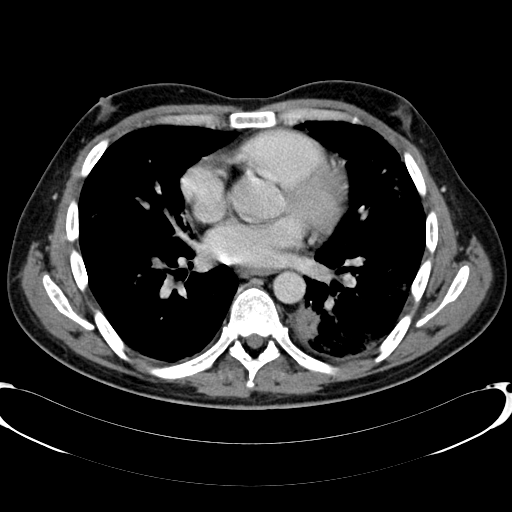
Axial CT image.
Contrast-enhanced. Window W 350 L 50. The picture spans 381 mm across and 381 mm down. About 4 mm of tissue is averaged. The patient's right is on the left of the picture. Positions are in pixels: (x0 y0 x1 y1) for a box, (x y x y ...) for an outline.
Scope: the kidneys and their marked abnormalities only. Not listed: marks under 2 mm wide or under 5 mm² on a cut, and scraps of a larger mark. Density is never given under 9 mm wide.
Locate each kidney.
This slice is roughly 10 cm above the level of the kidneys and shows no kidney.
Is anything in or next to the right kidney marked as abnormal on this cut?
No.
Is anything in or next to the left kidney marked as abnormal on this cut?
No.